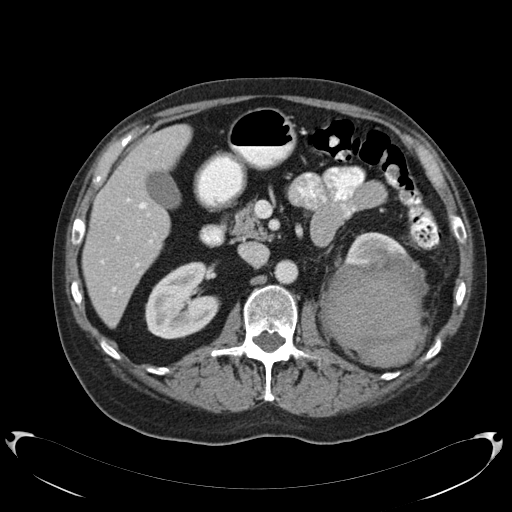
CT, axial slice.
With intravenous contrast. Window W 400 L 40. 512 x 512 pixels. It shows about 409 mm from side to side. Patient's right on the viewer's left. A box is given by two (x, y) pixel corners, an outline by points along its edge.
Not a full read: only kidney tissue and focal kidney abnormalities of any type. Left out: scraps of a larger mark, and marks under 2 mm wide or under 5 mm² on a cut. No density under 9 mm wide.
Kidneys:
Right kidney tissue: (143, 261)-(221, 340); the slice crosses its interpolar region. Left kidney tissue: outline (368, 233) (386, 235) (387, 237) (400, 244) (406, 251) (406, 254) (401, 252) (390, 252) (383, 249) (375, 250) (371, 254) (368, 261) (363, 266) (346, 263) (348, 253) (359, 235).
The left kidney has a focal lesion of 95 by 84 mm, outline (382, 249) (391, 252) (402, 252) (404, 254) (407, 254) (416, 265) (426, 285) (426, 294) (424, 295) (424, 298) (423, 297) (421, 301) (421, 328) (423, 329) (423, 341) (406, 364) (390, 368) (372, 367) (372, 365) (364, 364) (364, 361) (355, 350) (352, 348) (342, 348) (344, 347) (338, 344) (331, 332) (324, 326) (324, 323) (322, 323) (323, 294) (325, 293) (327, 285) (335, 277) (337, 273) (336, 270) (340, 268) (344, 263) (362, 266) (365, 264) (374, 250); mean about 60 HU, hypodense to the adjacent parenchyma (110 HU).
The right kidney shows no marked focal lesion here.